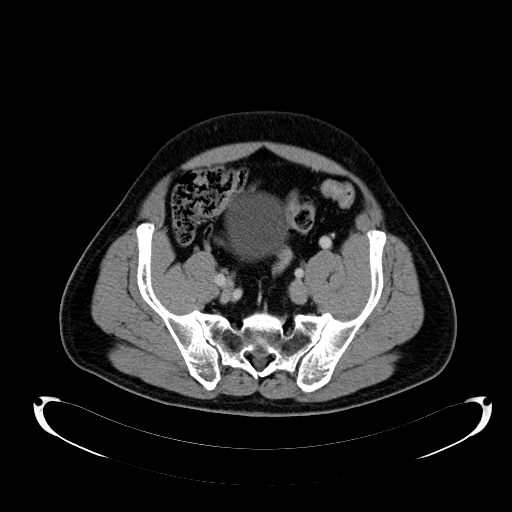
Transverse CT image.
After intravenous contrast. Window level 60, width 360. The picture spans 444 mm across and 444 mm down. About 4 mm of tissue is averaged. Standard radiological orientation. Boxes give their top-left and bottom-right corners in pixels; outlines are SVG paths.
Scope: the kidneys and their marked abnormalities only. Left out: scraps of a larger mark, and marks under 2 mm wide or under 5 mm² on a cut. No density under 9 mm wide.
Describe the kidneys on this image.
This slice is roughly 8 cm below the level of the kidneys and shows no kidney.